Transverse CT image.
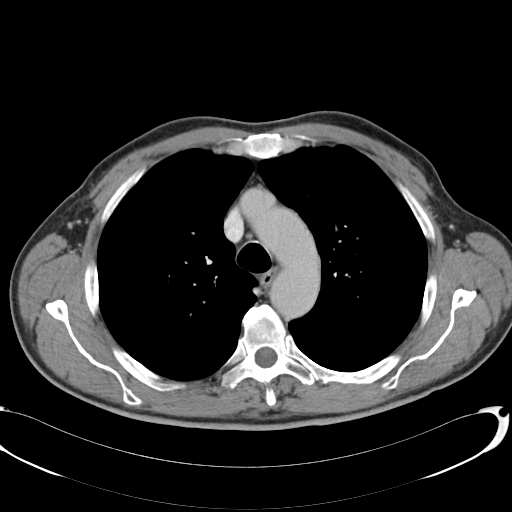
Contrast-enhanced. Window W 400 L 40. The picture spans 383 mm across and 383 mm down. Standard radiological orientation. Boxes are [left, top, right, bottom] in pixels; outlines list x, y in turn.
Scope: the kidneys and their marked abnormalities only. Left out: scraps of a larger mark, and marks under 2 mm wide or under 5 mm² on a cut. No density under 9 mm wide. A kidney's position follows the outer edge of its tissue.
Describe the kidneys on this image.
No kidney is on this slice, which lies about 22 cm above the level of the kidneys.